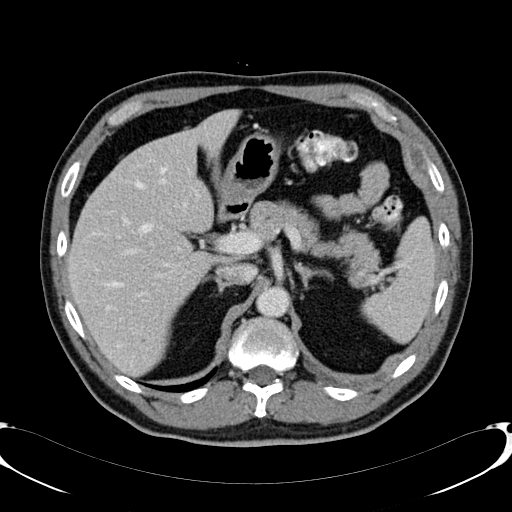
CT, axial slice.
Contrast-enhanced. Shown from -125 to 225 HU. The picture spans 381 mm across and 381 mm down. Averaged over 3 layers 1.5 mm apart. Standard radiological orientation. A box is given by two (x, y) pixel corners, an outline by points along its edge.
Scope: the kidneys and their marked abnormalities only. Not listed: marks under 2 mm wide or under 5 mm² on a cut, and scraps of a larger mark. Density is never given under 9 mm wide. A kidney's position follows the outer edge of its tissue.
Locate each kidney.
This slice is less than 3 cm above the level of the kidneys and shows no kidney.
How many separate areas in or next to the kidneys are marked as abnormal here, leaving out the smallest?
None.